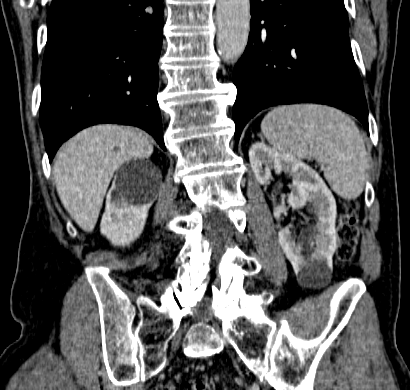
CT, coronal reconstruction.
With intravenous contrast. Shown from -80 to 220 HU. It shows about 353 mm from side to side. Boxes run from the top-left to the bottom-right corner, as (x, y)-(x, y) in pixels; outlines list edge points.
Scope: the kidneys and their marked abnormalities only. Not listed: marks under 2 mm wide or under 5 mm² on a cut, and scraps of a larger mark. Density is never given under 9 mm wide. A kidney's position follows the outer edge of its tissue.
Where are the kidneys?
Right kidney tissue: outline (113, 181) (116, 182) (116, 188) (111, 195) (112, 200) (114, 202) (116, 203) (121, 199) (120, 194) (132, 203) (154, 202) (147, 215) (146, 224) (140, 237) (131, 246) (125, 249) (113, 246) (110, 242) (108, 242) (105, 236) (100, 231) (100, 225) (102, 223) (106, 206) (106, 200). Left kidney tissue: outline (255, 143) (264, 143) (284, 155) (291, 155) (305, 162) (319, 174) (333, 194) (336, 202) (337, 214) (335, 224) (338, 235) (338, 245) (333, 257) (333, 270) (328, 267) (325, 262) (310, 262) (298, 272) (298, 275) (295, 275) (293, 268) (286, 258) (281, 247) (279, 232) (282, 228) (286, 228) (291, 232) (292, 237) (296, 242) (302, 242) (305, 248) (308, 249) (310, 246) (309, 244) (314, 241) (317, 219) (312, 209) (312, 205) (309, 202) (300, 209) (291, 207) (288, 203) (288, 197) (291, 192) (292, 180) (284, 172) (277, 174) (274, 171) (273, 171) (271, 173) (271, 178) (268, 183) (263, 185) (258, 182) (249, 162) (250, 148).
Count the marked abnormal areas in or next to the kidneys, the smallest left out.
Two.
The right kidney has a focal lesion of 49 x 43 mm, medial upper third, outline (132, 158) (144, 158) (150, 160) (156, 164) (156, 167) (159, 168) (158, 170) (162, 176) (161, 180) (163, 183) (163, 188) (155, 202) (150, 202) (148, 204) (132, 204) (128, 202) (122, 194) (120, 202) (112, 202) (111, 193) (116, 187) (115, 171) (124, 162) (127, 162); about 5 HU inside, near water density, lower than the kidney tissue beside it (about 115 HU).
31 x 26 mm focal lesion of the left kidney, lower third, outline (310, 261) (325, 261) (332, 270) (333, 274) (332, 280) (327, 287) (324, 287) (322, 289) (307, 289) (305, 287) (299, 286) (297, 280) (298, 270); mean about 10 HU, darker than the nearby kidney tissue (about 90 HU).